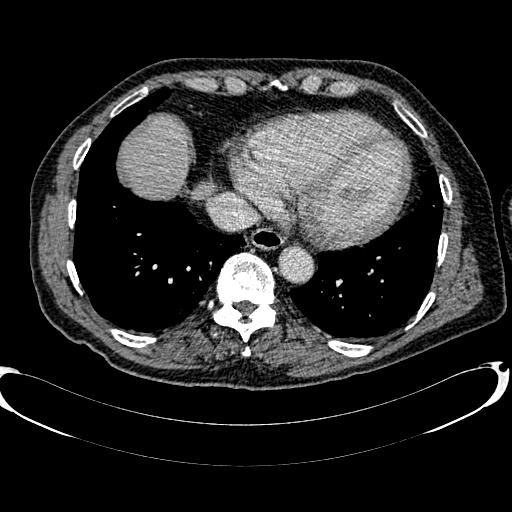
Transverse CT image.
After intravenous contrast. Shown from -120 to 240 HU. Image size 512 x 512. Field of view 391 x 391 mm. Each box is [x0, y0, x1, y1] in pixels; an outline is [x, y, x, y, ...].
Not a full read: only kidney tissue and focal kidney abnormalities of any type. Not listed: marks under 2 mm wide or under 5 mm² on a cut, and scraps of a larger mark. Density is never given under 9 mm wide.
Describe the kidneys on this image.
No kidney is on this slice, which lies about 7 cm above the level of the kidneys.